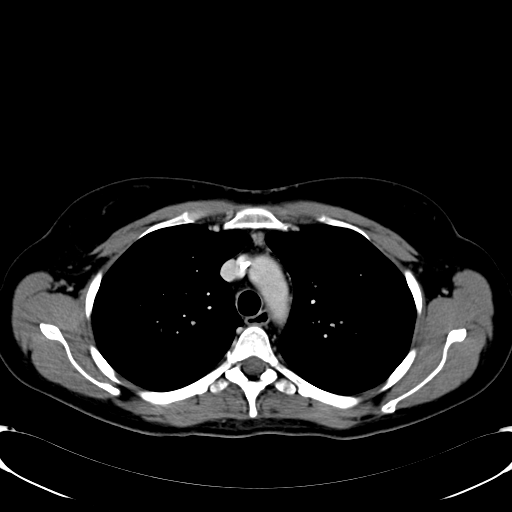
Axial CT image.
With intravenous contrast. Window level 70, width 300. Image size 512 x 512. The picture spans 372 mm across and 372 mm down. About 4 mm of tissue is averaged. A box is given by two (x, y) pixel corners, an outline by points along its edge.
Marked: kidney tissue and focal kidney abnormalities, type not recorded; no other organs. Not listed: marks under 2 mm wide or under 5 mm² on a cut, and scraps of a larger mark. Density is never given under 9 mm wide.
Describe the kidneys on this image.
No kidney is on this slice, which lies about 15 cm above the level of the kidneys.